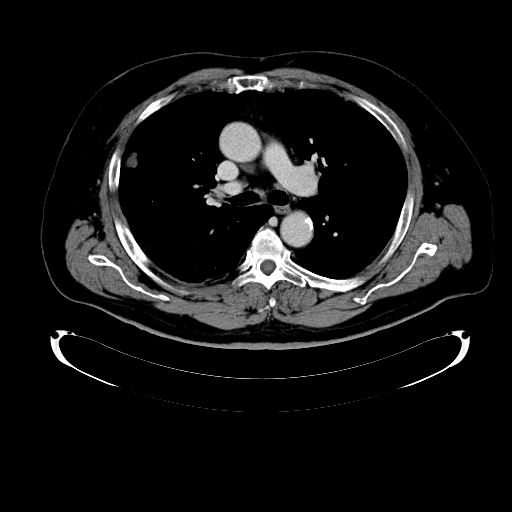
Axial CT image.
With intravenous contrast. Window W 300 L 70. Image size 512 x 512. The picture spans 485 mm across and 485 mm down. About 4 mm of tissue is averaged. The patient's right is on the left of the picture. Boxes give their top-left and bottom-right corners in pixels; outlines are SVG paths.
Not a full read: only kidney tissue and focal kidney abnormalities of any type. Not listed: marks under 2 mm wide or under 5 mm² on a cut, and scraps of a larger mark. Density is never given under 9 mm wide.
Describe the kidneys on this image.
No kidney is on this slice, which lies about 17 cm above the level of the kidneys.